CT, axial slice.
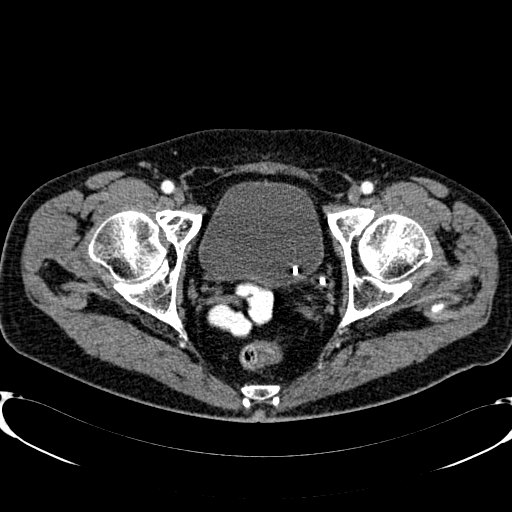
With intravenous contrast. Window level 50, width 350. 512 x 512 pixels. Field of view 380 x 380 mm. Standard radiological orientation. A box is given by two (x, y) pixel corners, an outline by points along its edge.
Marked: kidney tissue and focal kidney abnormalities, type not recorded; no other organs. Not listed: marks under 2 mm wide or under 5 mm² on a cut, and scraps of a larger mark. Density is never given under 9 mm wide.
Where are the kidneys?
The slice lies below the level of the kidneys, by about 19 cm; no kidney tissue is cut.
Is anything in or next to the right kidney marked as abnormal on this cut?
No.
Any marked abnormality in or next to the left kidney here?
No.